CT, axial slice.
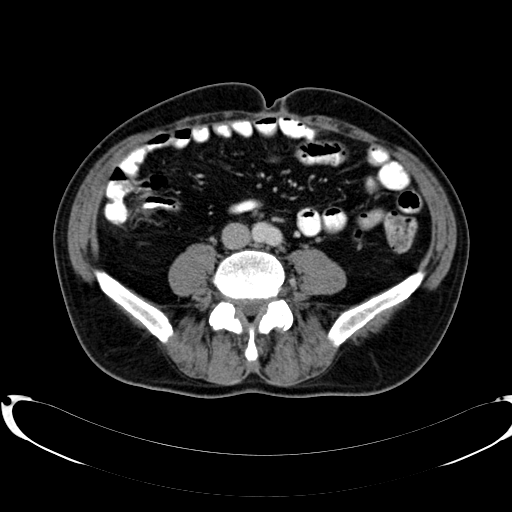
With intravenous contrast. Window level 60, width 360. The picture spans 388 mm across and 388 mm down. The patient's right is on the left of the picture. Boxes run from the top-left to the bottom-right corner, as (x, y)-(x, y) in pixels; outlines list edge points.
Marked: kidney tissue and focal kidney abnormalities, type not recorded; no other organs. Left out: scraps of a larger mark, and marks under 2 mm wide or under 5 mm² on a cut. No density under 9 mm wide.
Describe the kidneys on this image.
The slice lies below the level of the kidneys, by less than 3 cm; no kidney tissue is cut.